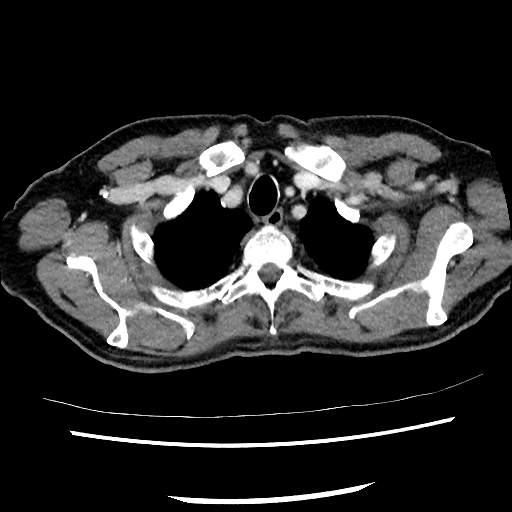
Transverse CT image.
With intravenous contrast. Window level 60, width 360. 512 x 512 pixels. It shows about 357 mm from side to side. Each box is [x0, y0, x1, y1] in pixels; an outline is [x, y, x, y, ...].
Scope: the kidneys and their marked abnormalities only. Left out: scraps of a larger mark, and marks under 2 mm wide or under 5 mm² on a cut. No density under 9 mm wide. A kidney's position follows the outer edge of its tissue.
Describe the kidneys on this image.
This slice is roughly 23 cm above the level of the kidneys and shows no kidney.